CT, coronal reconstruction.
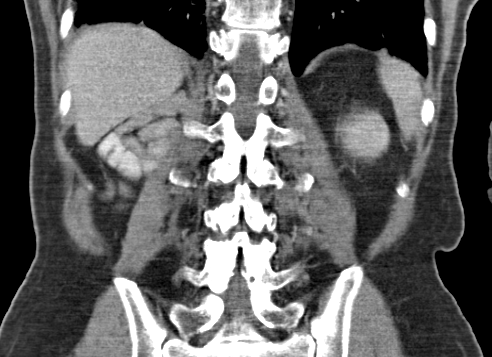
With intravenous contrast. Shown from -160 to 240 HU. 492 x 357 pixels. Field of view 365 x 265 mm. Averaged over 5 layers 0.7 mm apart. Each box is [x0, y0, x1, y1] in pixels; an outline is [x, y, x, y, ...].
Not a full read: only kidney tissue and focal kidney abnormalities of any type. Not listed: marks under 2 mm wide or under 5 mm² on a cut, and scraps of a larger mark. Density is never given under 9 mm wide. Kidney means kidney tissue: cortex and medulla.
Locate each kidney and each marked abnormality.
No right kidney on this image. Left kidney tissue: [337, 109, 392, 160].
No focal abnormality is marked in the left kidney on this image.